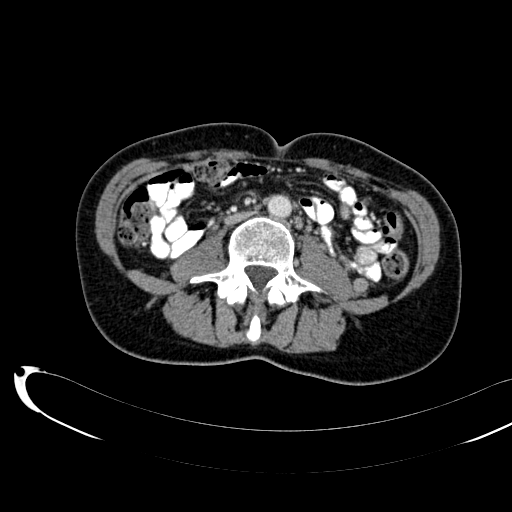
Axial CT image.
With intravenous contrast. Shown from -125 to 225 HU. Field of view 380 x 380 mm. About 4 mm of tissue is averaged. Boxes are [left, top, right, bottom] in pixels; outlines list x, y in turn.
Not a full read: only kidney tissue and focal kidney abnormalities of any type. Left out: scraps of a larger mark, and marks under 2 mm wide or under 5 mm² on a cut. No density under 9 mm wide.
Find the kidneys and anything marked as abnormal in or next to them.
No kidney is on this slice, which lies less than 3 cm below the level of the kidneys.